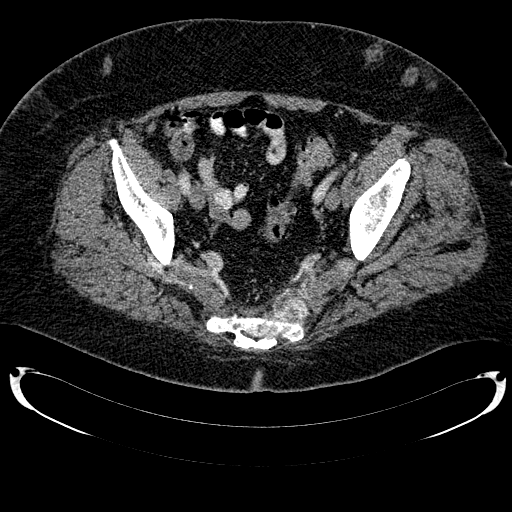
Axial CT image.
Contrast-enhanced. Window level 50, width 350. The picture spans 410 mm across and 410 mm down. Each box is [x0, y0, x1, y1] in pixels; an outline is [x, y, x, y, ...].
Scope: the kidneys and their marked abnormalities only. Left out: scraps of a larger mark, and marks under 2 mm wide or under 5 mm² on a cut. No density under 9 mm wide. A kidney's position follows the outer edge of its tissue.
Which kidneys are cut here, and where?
No kidney is on this slice, which lies about 10 cm below the level of the kidney.
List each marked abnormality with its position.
None.